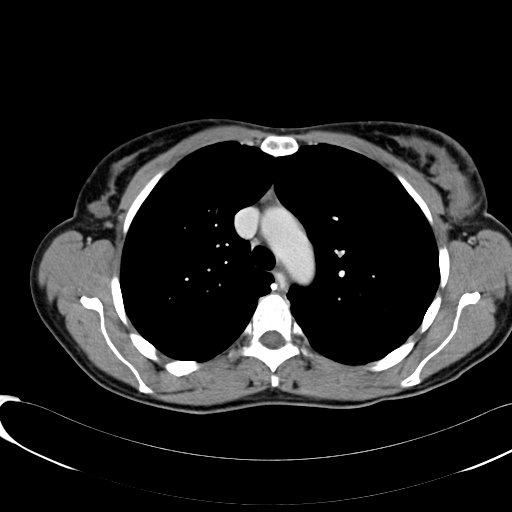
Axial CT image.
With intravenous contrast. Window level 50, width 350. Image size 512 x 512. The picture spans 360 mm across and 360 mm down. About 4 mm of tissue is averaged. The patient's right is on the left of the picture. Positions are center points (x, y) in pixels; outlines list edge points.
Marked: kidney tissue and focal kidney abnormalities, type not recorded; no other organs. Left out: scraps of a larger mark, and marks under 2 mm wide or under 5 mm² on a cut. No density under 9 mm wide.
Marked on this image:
No kidney is on this slice, which lies roughly 17 cm above the level of the kidneys.